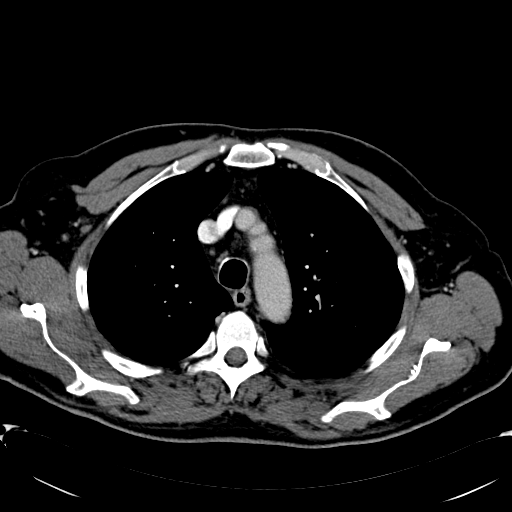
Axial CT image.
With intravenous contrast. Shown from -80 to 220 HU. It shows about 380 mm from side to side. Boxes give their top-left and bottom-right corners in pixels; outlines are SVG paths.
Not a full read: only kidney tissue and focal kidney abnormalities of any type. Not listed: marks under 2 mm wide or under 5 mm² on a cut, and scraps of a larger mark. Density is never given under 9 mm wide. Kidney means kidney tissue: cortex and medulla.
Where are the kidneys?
No kidney is on this slice, which lies roughly 22 cm above the level of the kidney.
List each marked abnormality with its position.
None.